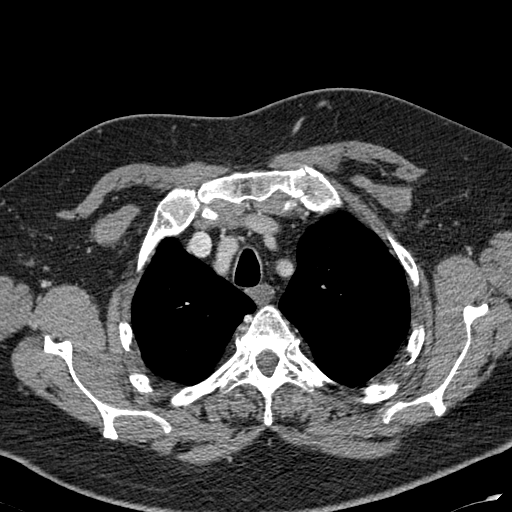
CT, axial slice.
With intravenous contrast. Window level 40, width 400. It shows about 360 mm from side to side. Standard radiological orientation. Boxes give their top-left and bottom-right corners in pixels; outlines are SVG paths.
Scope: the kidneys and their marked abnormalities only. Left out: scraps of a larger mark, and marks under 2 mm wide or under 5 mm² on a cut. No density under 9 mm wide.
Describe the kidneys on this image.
No kidney is on this slice, which lies roughly 23 cm above the level of the kidneys.